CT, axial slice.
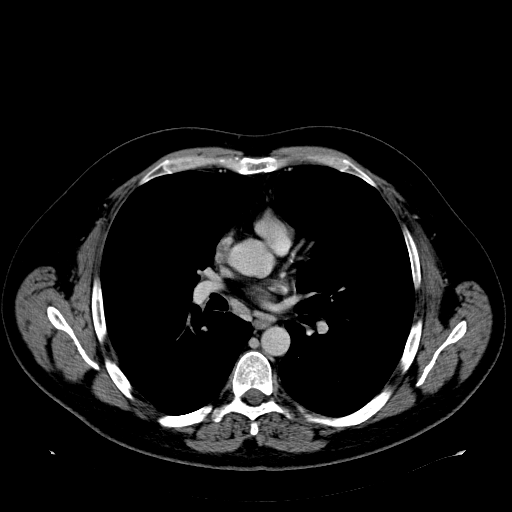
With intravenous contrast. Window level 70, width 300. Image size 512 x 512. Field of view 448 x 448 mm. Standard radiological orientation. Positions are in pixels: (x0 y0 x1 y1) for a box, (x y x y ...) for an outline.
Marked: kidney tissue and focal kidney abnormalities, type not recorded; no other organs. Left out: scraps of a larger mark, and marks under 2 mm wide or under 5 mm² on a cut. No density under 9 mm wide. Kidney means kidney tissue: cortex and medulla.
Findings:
No kidney is on this slice, which lies roughly 15 cm above the level of the kidneys.